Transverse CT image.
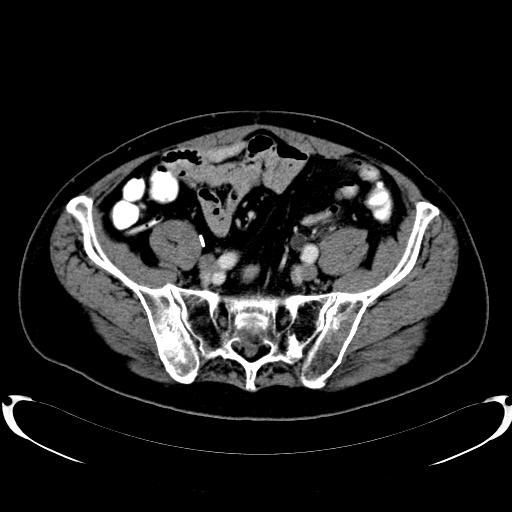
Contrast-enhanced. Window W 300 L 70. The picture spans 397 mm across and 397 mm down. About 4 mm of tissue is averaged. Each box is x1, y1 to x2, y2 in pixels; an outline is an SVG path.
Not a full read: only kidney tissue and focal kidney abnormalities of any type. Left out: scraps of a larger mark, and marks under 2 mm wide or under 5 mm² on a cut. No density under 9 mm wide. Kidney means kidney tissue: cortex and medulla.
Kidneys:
The slice lies below the level of the kidneys, by roughly 7 cm; no kidney tissue is cut.